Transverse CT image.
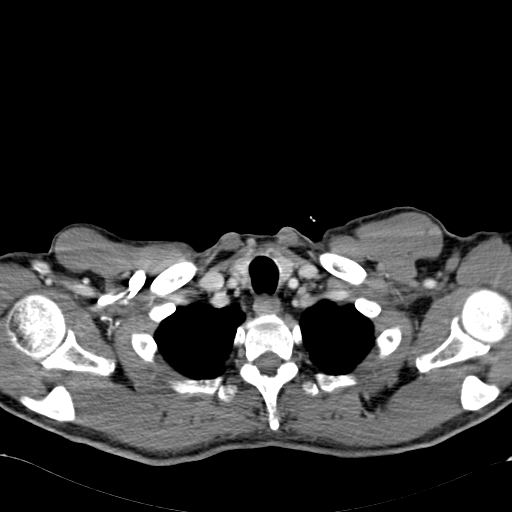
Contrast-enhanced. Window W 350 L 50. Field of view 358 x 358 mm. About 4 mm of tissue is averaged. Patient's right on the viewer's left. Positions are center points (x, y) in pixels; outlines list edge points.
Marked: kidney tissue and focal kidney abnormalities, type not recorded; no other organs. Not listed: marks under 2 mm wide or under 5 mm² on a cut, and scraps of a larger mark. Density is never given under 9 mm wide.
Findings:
No kidney is on this slice, which lies about 26 cm above the level of the kidney.